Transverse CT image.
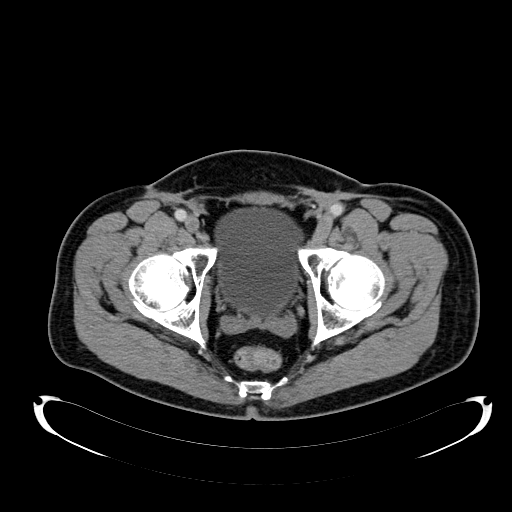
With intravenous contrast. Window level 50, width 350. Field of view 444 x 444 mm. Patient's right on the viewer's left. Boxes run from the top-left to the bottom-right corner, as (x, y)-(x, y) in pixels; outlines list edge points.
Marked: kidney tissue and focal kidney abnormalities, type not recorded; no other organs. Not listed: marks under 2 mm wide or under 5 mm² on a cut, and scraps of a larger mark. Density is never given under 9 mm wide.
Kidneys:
This slice is roughly 16 cm below the level of the kidneys and shows no kidney.